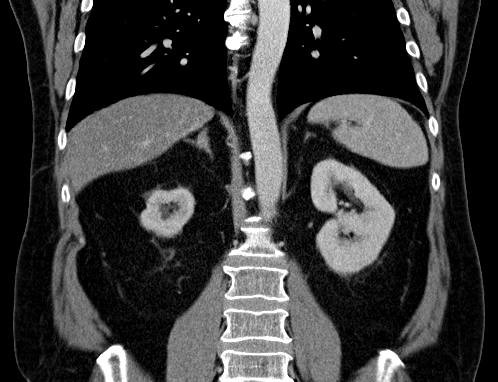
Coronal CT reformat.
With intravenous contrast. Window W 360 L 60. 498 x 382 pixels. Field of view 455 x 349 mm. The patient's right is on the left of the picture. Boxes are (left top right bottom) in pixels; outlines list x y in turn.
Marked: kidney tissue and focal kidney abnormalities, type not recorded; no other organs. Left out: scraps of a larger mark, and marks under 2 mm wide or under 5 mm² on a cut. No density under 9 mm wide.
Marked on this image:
Right kidney tissue: (139 185 196 239). The left renal parenchyma is at (309 156 397 275).
No lesion is recorded in either kidney on this cut.